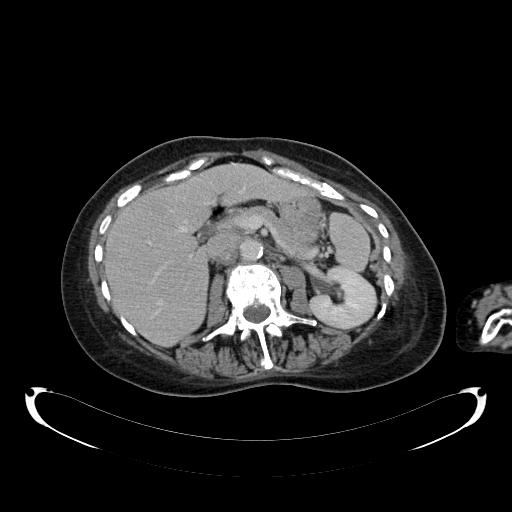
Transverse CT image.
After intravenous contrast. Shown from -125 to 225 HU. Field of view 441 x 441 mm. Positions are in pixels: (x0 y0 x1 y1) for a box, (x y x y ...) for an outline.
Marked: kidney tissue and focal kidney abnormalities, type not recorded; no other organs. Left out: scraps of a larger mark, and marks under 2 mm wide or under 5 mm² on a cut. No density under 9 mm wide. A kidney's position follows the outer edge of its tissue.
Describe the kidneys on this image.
The right kidney is not seen on this cut. Left kidney tissue: outline (339 266 359 274 376 290 377 307 375 313 369 321 351 329 338 329 324 324 314 316 309 307 311 298 319 294 330 296 330 300 334 304 340 304 343 301 344 292 341 289 341 286 337 283 331 285 327 277 327 273 330 268), cut through its middle third.
The left kidney shows no marked abnormality here.